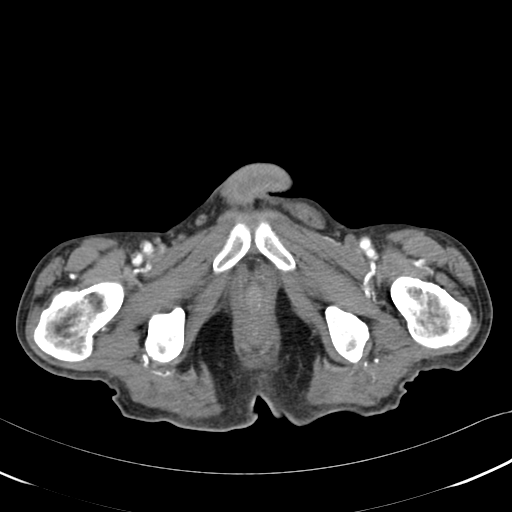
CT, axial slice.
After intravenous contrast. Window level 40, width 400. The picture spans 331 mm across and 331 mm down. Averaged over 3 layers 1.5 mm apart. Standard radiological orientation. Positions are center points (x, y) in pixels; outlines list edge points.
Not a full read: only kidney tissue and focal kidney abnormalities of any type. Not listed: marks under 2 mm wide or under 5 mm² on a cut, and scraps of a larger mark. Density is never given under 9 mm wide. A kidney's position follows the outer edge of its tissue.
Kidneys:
This slice is roughly 22 cm below the level of the kidneys and shows no kidney.